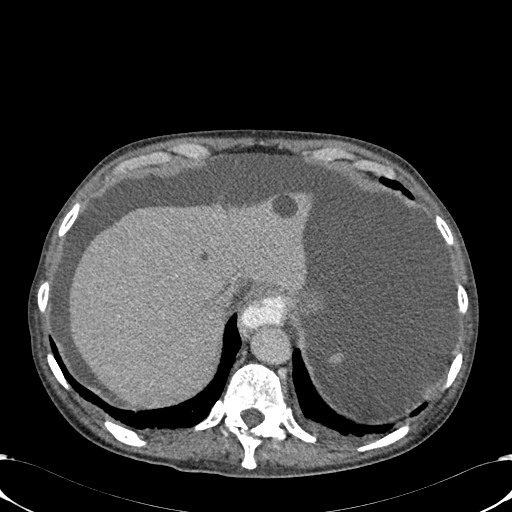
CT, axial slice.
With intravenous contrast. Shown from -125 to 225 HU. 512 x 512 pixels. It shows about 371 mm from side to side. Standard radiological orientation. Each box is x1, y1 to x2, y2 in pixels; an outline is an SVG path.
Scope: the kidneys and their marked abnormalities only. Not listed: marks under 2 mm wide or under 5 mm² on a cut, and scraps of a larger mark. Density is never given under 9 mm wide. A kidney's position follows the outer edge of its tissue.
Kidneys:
No kidney is on this slice, which lies about 7 cm above the level of the kidneys.